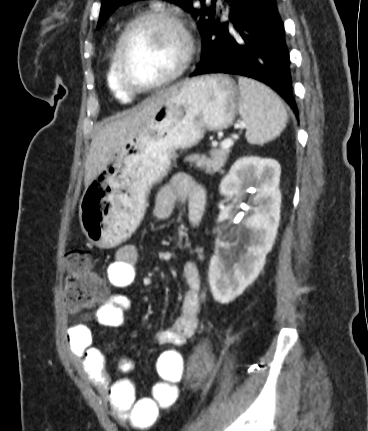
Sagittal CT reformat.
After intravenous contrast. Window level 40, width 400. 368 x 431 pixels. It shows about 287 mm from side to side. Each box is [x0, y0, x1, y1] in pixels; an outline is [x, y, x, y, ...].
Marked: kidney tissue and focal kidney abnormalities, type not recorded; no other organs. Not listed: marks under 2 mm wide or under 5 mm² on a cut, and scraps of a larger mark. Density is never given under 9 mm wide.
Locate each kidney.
The left renal parenchyma is at [206, 153, 283, 306].
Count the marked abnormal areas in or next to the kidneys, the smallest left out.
None.
The left kidney shows no marked abnormality here.